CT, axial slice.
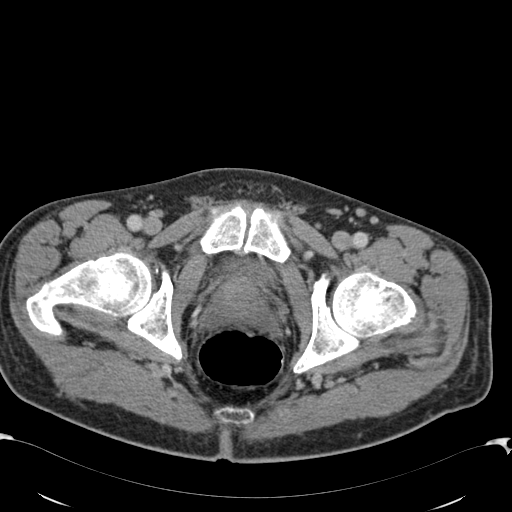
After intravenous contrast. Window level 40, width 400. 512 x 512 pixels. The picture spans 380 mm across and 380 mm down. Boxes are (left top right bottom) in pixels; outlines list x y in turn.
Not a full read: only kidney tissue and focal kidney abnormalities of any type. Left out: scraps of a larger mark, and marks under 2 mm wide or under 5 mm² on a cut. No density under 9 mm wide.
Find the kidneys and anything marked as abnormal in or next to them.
This slice is roughly 11 cm below the level of the kidneys and shows no kidney.